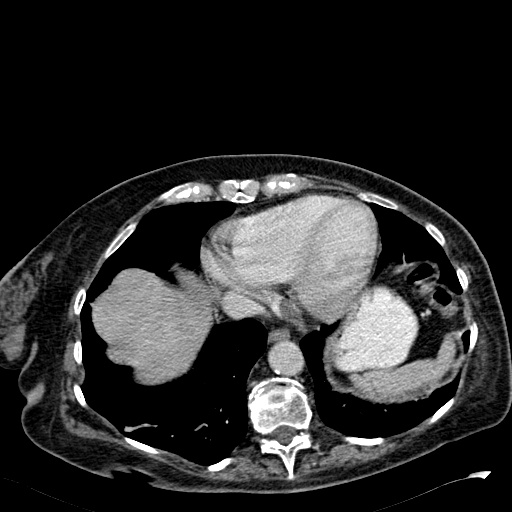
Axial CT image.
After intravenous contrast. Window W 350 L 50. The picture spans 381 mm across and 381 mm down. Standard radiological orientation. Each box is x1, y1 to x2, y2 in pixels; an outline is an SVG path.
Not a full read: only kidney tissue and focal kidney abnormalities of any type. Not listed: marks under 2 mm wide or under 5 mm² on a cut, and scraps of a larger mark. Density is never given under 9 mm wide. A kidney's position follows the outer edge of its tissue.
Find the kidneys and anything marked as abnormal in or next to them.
The slice lies above the level of the kidneys, by roughly 3 cm; no kidney tissue is cut.